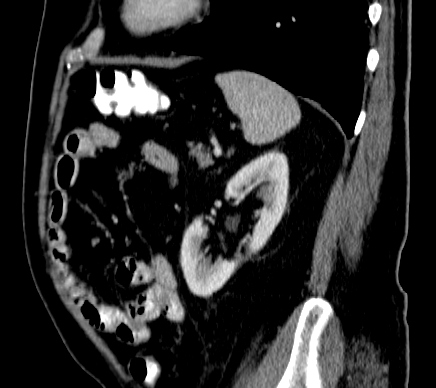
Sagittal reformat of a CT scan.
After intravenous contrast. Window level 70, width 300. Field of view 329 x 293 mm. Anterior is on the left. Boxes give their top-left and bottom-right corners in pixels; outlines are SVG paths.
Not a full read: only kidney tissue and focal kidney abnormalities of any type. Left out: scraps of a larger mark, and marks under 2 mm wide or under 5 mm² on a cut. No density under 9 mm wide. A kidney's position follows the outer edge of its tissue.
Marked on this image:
Left kidney tissue: in two parts, outline M196 218H201L203 221L202 249L204 250V254L207 257H210L213 262L219 258L234 259L236 257H240L241 259L240 264L228 281L209 298L197 296L193 294L189 289L184 276L180 259L181 245L184 233L187 227Z and outline M275 150L281 151L286 156L288 162L289 189L287 204L285 212L280 222L274 229L272 235L260 250L249 255L248 241L256 225L259 211L264 203L263 199L258 195L261 186L253 185L237 197H228L225 193L229 180L242 167L258 156L263 155L266 151Z.
No lesion is recorded in the left kidney on this cut.